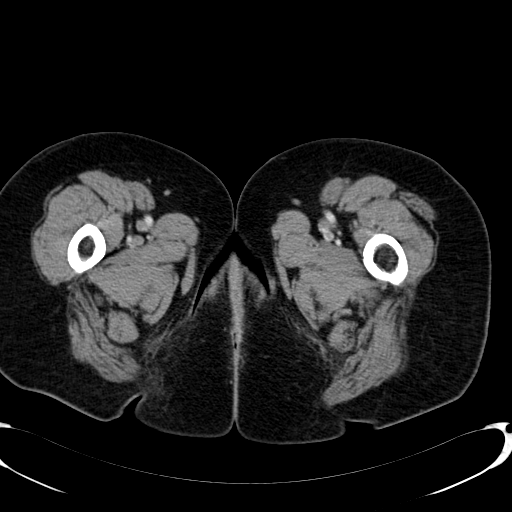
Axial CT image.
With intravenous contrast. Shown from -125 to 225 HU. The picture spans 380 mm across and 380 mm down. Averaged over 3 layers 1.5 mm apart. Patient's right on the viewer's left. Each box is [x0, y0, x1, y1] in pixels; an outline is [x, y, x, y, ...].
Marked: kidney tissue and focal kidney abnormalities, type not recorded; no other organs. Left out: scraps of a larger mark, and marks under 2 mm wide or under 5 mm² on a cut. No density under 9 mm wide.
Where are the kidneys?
This slice is about 24 cm below the level of the kidneys and shows no kidney.
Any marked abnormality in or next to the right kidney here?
No.
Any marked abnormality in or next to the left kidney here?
No.